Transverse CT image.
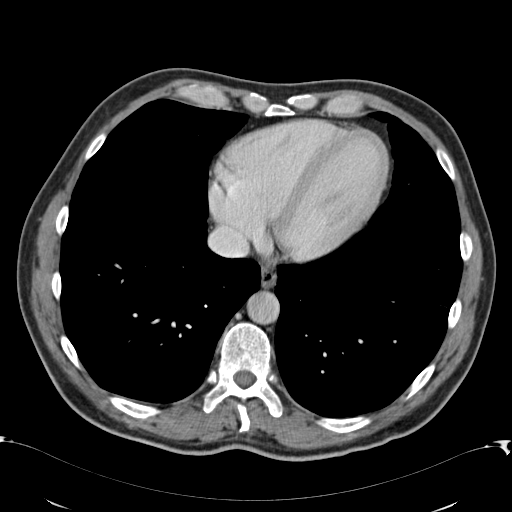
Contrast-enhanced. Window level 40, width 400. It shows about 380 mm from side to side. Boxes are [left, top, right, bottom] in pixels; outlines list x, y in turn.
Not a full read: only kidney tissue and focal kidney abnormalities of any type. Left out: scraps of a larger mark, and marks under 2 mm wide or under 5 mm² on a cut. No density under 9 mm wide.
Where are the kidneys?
The slice lies above the level of the kidneys, by about 5 cm; no kidney tissue is cut.
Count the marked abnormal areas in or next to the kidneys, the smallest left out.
None.